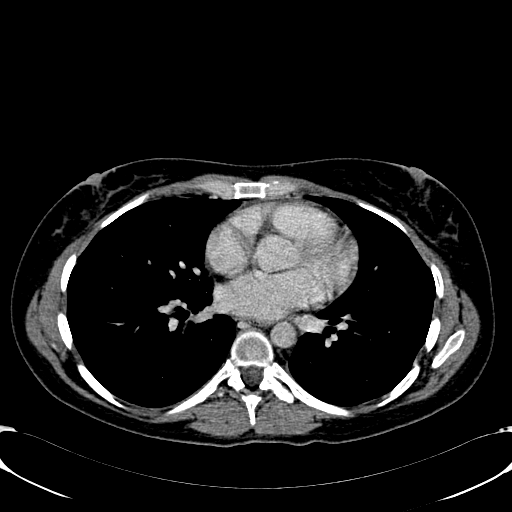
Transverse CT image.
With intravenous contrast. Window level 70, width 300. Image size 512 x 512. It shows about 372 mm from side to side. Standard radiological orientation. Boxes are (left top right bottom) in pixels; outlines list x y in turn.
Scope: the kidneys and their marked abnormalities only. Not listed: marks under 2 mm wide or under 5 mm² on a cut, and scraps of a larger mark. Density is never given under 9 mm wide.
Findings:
The slice lies above the level of the kidneys, by roughly 9 cm; no kidney tissue is cut.